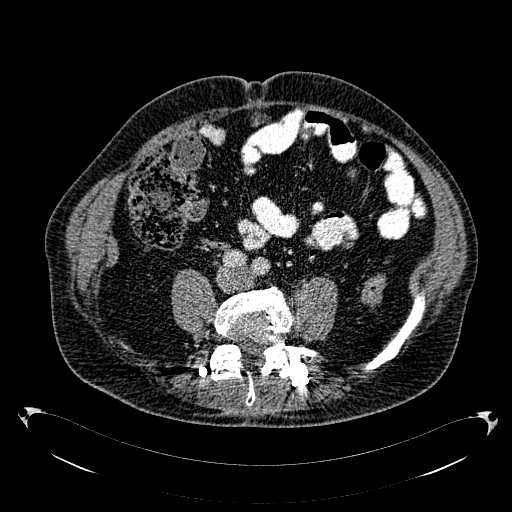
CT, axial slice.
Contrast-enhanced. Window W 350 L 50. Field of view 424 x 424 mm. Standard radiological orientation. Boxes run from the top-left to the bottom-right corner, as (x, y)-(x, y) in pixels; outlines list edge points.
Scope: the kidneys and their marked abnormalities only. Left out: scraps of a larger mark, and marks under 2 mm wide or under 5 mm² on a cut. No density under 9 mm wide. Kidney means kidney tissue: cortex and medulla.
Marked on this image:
This slice is about 3 cm below the level of the kidney and shows no kidney.